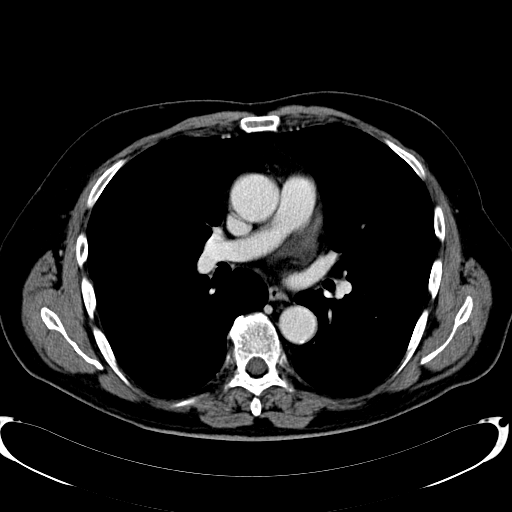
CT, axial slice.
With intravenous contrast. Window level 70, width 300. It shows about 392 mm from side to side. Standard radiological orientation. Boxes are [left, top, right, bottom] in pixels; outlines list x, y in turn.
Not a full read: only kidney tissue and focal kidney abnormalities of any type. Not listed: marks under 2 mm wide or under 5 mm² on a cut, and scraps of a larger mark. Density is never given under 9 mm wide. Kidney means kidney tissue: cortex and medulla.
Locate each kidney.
This slice is about 14 cm above the level of the kidneys and shows no kidney.
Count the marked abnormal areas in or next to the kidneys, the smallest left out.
None.